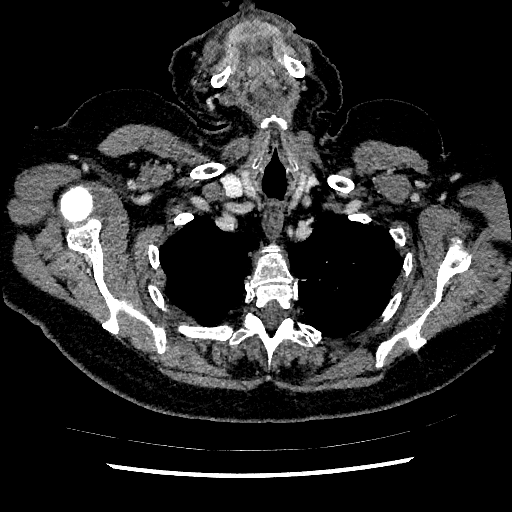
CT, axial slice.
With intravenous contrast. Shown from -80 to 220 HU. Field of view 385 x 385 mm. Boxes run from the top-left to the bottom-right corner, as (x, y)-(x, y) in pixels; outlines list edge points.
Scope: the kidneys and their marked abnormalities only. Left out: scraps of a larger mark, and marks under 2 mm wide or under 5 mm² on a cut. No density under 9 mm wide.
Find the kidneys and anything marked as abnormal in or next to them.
This slice is roughly 18 cm above the level of the kidneys and shows no kidney.